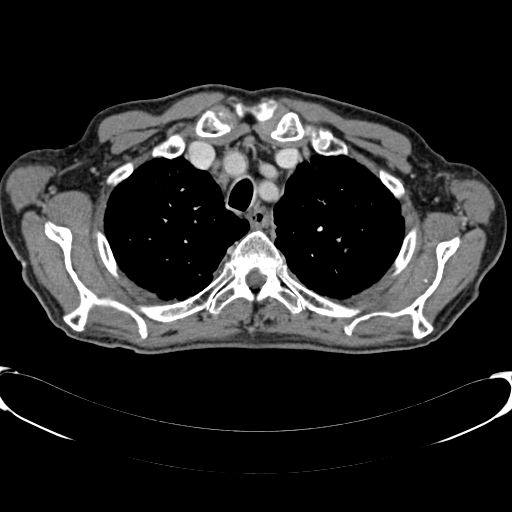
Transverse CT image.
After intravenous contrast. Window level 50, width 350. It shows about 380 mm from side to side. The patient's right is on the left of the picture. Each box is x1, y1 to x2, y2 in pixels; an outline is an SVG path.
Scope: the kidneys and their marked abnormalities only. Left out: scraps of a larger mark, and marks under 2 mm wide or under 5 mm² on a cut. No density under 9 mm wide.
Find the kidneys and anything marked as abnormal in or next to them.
The slice lies above the level of the kidneys, by about 23 cm; no kidney tissue is cut.